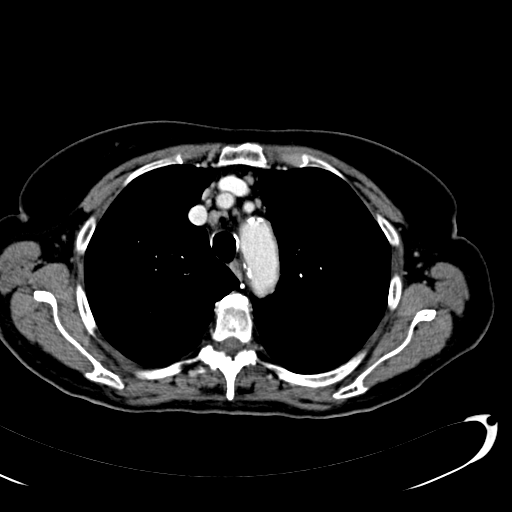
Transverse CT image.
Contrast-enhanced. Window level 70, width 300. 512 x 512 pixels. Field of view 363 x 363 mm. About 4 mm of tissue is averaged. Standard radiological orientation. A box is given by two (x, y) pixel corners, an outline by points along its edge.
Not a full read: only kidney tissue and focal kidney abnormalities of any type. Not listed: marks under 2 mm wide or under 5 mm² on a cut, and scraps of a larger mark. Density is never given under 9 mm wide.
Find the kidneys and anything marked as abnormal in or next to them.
The slice lies above the level of the kidneys, by about 21 cm; no kidney tissue is cut.